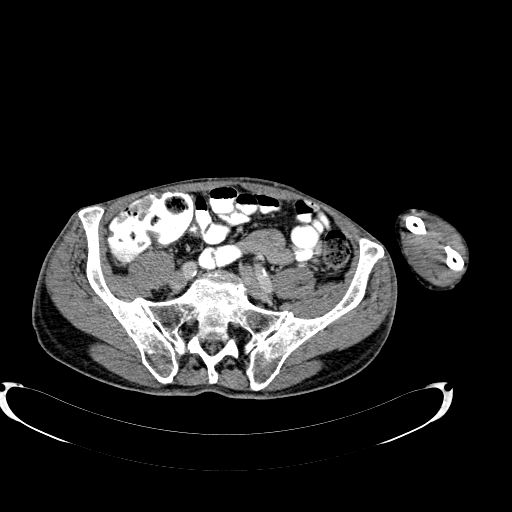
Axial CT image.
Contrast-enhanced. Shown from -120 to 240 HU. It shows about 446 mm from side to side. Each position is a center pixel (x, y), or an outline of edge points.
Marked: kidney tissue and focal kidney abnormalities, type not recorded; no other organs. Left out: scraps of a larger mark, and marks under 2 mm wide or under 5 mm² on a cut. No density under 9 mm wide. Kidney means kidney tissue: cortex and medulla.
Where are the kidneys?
The slice lies below the level of the kidneys, by about 7 cm; no kidney tissue is cut.
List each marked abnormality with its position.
None.